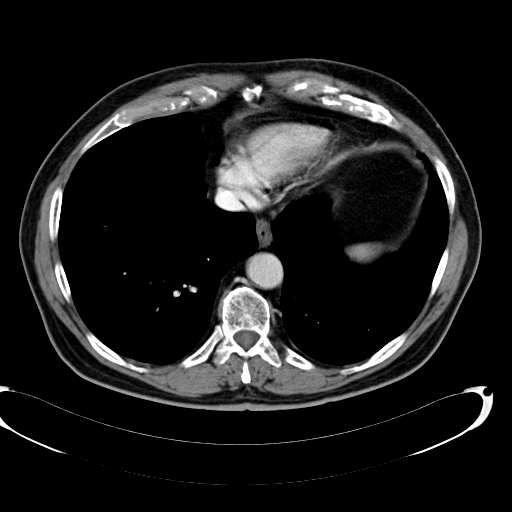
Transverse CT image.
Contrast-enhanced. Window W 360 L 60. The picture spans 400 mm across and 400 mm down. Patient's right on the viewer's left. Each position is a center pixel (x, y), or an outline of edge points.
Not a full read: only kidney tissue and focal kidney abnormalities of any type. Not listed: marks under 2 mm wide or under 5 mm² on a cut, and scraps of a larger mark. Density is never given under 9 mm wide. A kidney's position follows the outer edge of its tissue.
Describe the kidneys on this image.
This slice is about 8 cm above the level of the kidney and shows no kidney.